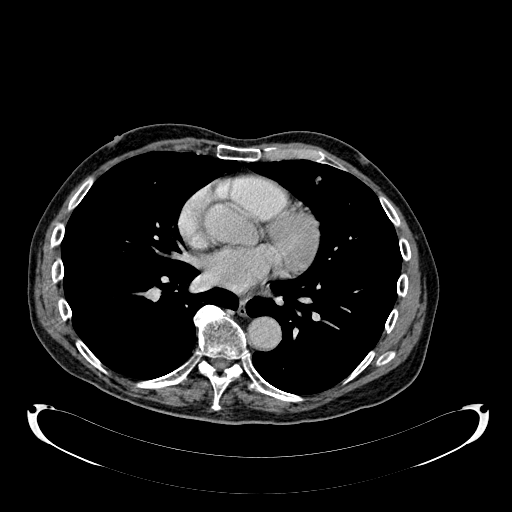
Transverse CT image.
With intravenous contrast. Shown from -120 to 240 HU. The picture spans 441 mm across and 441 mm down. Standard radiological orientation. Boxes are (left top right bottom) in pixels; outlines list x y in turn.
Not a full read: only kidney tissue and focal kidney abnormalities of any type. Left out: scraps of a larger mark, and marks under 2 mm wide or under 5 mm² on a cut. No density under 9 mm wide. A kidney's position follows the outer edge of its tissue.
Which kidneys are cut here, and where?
The slice lies above the level of the kidneys, by roughly 10 cm; no kidney tissue is cut.
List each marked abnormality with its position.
None.